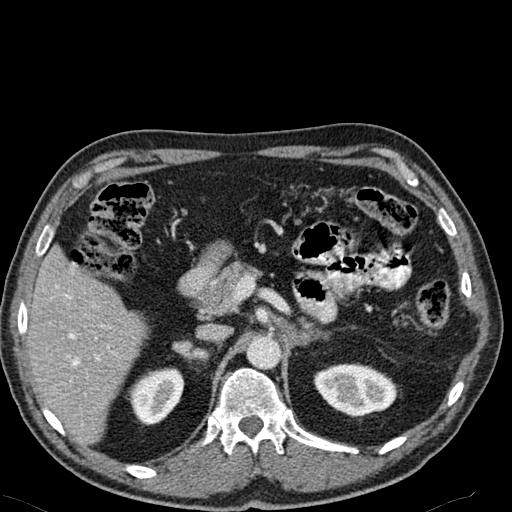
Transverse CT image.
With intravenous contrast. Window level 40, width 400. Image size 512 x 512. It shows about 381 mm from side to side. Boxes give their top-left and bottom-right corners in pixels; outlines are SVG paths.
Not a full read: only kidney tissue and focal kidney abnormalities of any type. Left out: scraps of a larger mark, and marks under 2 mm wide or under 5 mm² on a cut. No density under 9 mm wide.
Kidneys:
Right kidney tissue: x1=130 y1=368 x2=186 y2=425; the slice crosses its upper third. The left renal parenchyma is at x1=314 y1=362 x2=398 y2=419, at the level of its upper third.
No focal abnormality is marked in either kidney on this image.